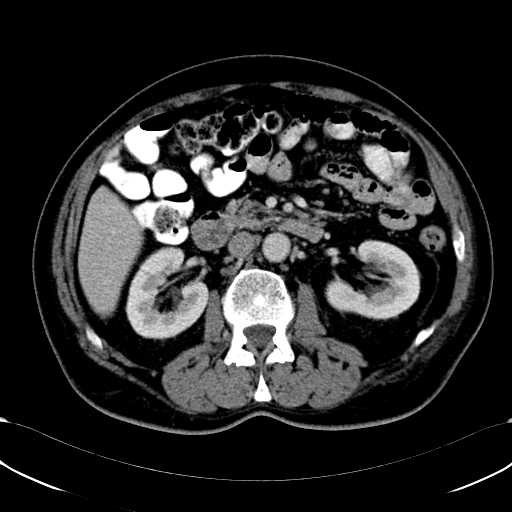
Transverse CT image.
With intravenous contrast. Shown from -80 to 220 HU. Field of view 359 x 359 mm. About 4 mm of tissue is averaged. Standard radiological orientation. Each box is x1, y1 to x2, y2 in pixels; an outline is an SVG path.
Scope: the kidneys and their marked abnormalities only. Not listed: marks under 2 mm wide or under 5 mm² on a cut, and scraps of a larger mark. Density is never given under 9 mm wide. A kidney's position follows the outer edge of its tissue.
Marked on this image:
Right kidney tissue: x1=125 y1=246 x2=210 y2=340. The left renal parenchyma is at x1=325 y1=239 x2=421 y2=321, at the level of its middle third.
No focal lesion is recorded in the left kidney on this cut.